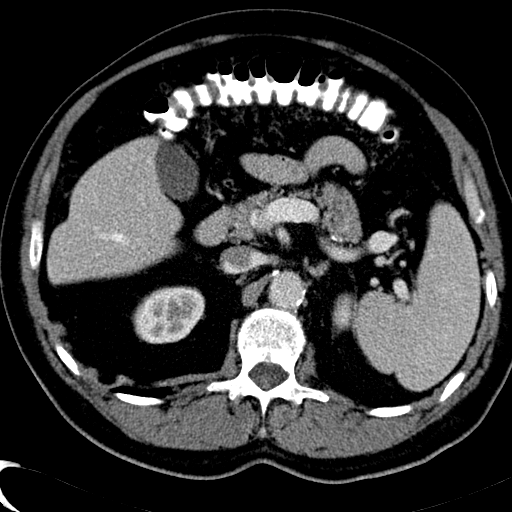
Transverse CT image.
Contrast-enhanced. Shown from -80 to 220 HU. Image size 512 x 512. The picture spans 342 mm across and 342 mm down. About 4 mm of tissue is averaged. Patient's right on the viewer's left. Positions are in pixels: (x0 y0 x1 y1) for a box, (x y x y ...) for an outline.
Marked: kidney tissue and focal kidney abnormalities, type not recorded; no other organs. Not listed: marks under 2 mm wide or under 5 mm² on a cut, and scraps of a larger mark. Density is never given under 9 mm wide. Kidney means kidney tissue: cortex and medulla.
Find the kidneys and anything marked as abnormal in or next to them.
Right kidney tissue: outline (165 287 190 287 191 289 198 290 204 296 205 310 201 319 196 324 195 328 186 337 181 338 180 340 176 340 175 340 177 342 173 343 151 344 147 341 142 340 141 336 136 331 136 310 138 309 139 305 145 300 145 298 147 298 151 293 159 289 164 289), at the level of its upper third. Left kidney tissue: outline (343 295 352 296 355 304 353 305 352 320 350 321 350 326 348 326 347 328 338 329 334 325 334 308 335 307 335 302 337 301 337 299 340 296), at the level of its upper third.
No focal abnormality is marked in either kidney on this image.